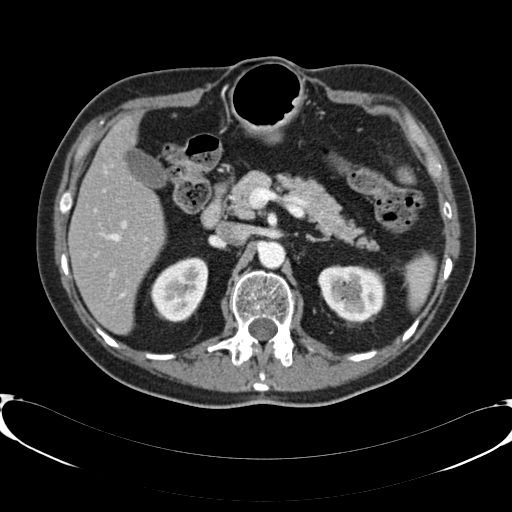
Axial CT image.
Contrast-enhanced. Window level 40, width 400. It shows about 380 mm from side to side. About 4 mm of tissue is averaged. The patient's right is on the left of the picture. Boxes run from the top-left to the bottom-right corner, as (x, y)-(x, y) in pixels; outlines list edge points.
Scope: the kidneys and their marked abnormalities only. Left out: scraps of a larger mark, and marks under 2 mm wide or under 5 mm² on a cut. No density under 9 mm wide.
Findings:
Right kidney (150, 257)-(210, 323); the slice crosses its upper pole. Left kidney tissue: (317, 265)-(386, 324); the slice crosses its upper pole.
No focal abnormality is recorded in either kidney on this cut.